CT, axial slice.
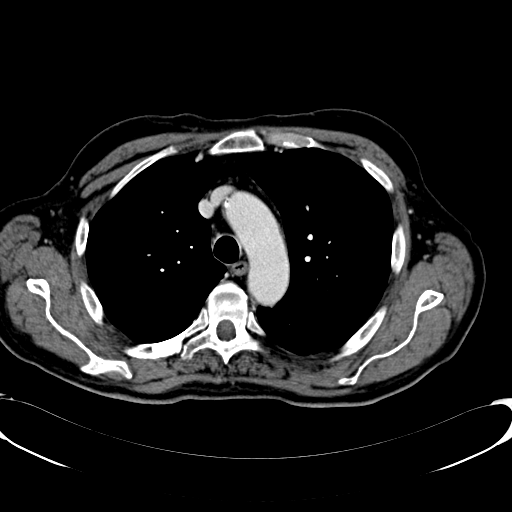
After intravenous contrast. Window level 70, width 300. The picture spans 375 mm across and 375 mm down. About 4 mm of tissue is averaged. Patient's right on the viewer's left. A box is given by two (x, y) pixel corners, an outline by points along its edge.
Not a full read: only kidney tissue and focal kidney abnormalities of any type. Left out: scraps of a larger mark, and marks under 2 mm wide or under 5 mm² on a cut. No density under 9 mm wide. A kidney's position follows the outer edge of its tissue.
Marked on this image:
This slice is roughly 20 cm above the level of the kidneys and shows no kidney.